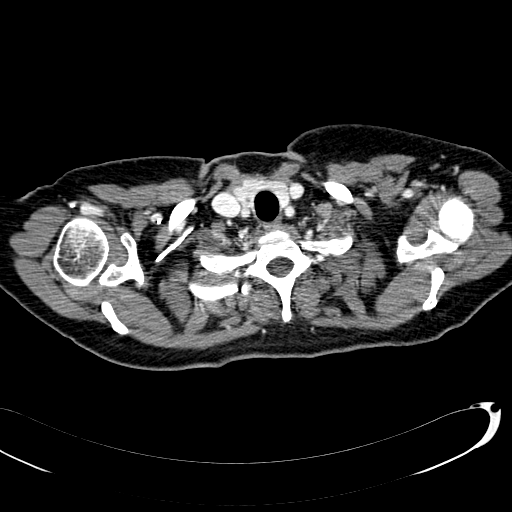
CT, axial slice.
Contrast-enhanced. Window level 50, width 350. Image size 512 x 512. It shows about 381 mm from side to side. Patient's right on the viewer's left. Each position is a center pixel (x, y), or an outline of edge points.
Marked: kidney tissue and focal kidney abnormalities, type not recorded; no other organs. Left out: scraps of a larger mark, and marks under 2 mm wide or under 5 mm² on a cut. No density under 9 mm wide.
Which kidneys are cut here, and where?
No kidney is on this slice, which lies about 27 cm above the level of the kidneys.
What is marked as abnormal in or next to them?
None.